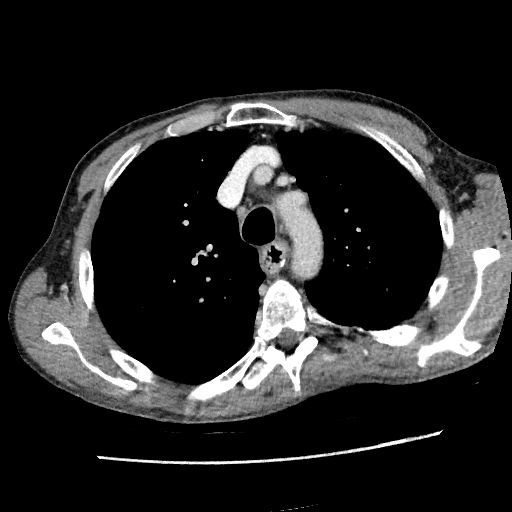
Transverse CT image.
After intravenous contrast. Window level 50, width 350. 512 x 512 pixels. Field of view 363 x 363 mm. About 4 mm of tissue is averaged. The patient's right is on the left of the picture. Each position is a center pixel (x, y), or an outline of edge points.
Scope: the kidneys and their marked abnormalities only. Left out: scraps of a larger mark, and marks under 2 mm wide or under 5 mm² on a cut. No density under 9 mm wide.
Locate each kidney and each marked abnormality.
The slice lies above the level of the kidneys, by roughly 15 cm; no kidney tissue is cut.